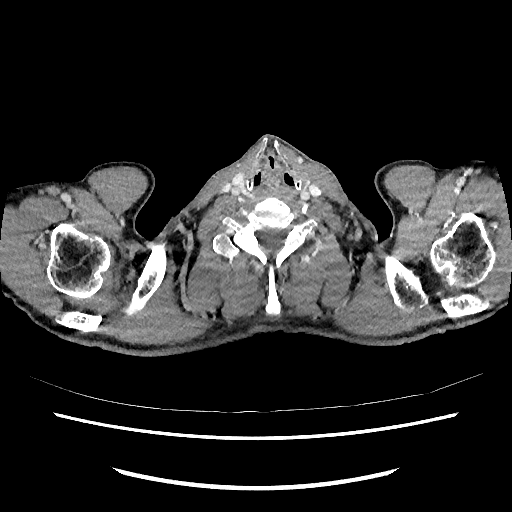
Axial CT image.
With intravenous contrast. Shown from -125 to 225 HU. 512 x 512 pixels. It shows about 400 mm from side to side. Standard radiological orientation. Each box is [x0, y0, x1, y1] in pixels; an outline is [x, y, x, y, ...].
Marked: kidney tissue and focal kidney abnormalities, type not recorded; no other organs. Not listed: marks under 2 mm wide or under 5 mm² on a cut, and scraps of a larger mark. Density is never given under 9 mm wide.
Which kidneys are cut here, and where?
This slice is roughly 30 cm above the level of the kidneys and shows no kidney.
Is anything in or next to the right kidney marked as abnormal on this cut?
No.
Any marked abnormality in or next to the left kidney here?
No.